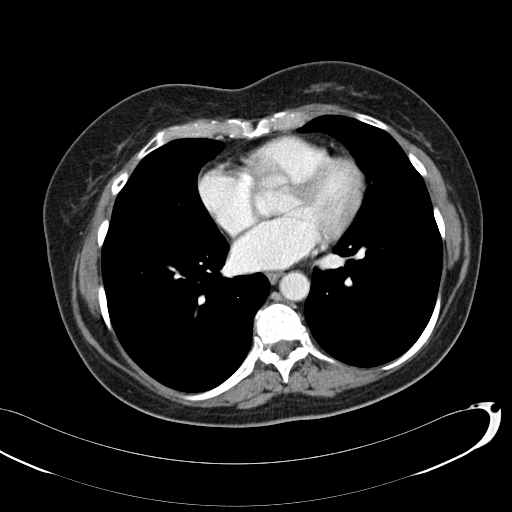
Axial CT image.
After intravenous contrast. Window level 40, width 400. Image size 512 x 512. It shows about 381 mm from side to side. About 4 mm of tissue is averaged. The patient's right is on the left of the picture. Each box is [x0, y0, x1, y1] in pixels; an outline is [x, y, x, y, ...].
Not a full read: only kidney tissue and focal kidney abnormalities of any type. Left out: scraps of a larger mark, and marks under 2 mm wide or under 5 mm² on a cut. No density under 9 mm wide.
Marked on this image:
This slice is roughly 12 cm above the level of the kidneys and shows no kidney.